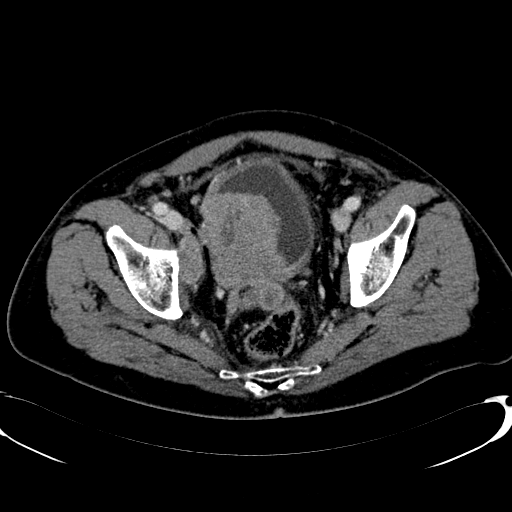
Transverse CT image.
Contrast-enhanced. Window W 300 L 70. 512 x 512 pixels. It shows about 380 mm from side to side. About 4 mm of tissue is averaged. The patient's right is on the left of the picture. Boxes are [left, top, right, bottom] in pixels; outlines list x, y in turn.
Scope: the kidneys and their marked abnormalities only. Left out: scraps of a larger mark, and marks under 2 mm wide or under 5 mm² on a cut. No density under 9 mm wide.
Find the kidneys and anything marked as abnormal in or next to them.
No kidney is on this slice, which lies about 14 cm below the level of the kidneys.